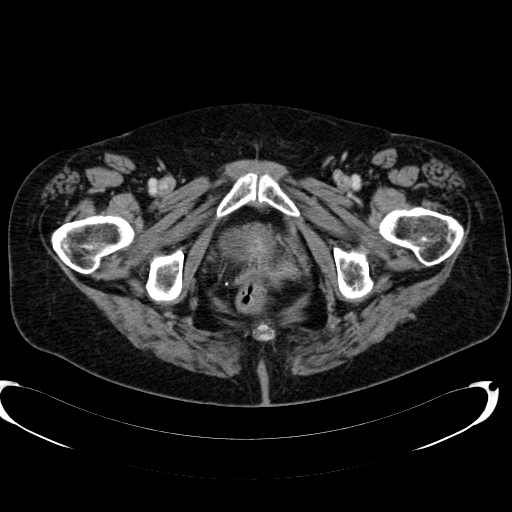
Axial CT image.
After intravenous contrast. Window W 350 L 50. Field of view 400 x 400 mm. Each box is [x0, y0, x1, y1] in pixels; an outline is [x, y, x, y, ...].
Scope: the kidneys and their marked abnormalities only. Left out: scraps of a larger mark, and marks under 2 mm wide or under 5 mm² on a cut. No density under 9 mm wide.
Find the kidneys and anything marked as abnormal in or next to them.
This slice is roughly 16 cm below the level of the kidneys and shows no kidney.